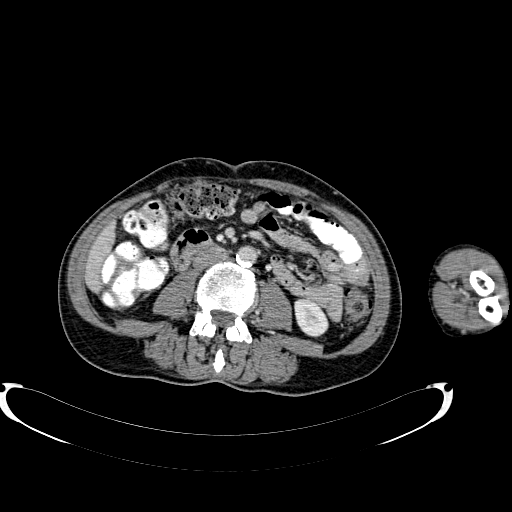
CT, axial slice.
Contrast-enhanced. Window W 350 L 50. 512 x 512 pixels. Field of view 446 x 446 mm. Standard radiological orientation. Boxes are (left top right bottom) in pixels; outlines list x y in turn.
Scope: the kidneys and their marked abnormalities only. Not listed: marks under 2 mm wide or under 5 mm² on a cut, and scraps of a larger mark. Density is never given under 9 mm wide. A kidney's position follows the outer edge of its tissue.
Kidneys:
The right kidney ends at about this level. The left renal parenchyma is at (292 297 330 339), cut through its lower pole.